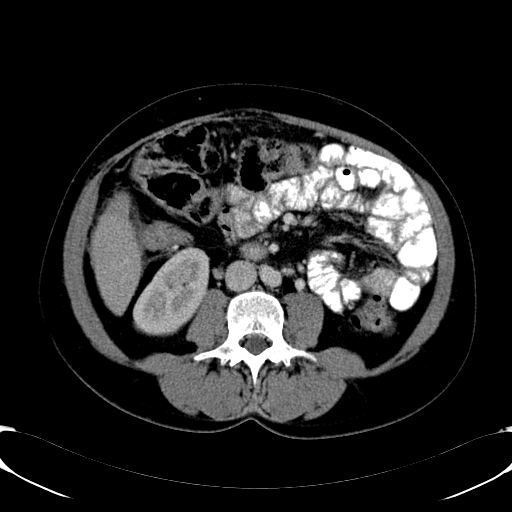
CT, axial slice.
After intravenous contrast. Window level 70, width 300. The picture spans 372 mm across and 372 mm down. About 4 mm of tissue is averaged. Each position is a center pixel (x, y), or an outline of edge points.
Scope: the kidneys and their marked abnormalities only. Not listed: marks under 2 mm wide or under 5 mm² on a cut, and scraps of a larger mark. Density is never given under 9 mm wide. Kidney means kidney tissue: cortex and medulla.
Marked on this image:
Right kidney tissue: outline (187, 248) (201, 249) (207, 255) (210, 264) (209, 283) (206, 292) (197, 308) (190, 319) (176, 333) (165, 337) (160, 337) (153, 334) (141, 334) (137, 332) (133, 325) (133, 306) (136, 299) (151, 281) (154, 274) (167, 261) (174, 257) (180, 251), at the level of its lower pole. No left kidney on this image.
No focal abnormality is marked in the right kidney on this image.